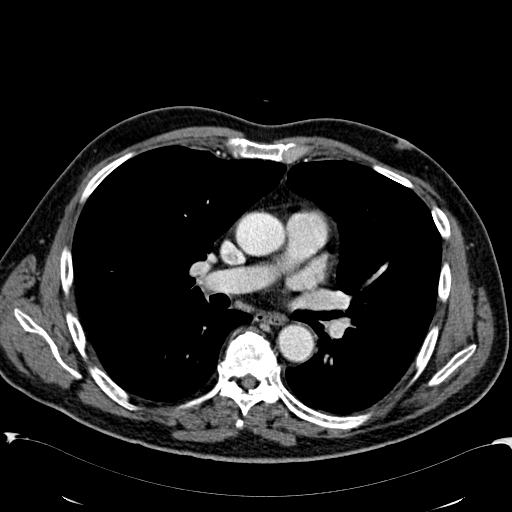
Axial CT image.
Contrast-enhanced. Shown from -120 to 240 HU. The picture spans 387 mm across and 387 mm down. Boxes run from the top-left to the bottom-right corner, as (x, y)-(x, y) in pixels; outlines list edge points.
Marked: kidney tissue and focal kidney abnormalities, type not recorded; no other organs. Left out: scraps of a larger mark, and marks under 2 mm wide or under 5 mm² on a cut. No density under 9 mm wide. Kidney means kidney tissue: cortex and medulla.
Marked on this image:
The slice lies above the level of the kidneys, by about 13 cm; no kidney tissue is cut.